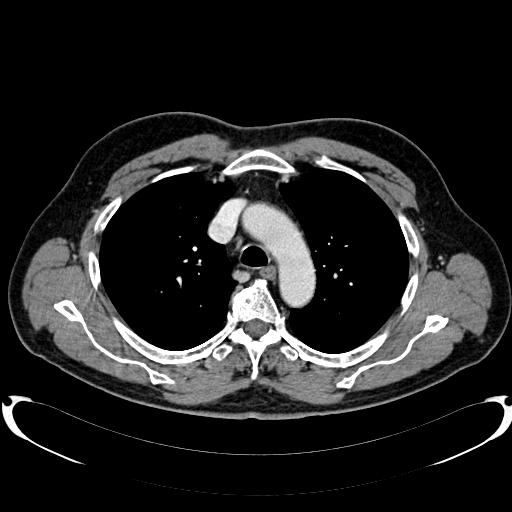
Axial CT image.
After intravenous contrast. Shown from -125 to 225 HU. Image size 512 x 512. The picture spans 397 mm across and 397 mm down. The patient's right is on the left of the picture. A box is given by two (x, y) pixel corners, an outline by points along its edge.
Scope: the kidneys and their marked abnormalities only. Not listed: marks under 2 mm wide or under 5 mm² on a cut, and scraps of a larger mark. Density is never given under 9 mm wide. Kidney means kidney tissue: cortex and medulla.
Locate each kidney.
This slice is about 21 cm above the level of the kidneys and shows no kidney.
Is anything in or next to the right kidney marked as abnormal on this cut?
No.
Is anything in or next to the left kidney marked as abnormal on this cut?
No.